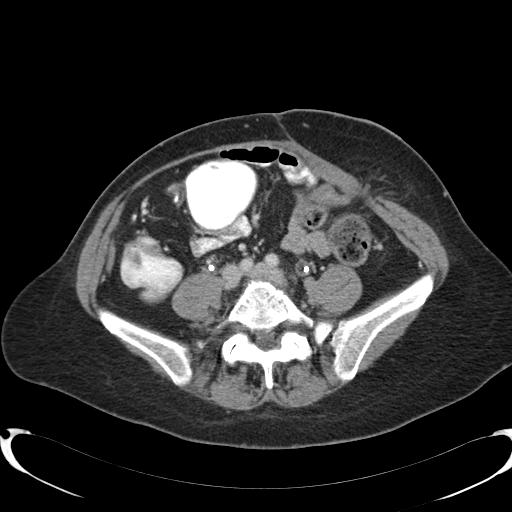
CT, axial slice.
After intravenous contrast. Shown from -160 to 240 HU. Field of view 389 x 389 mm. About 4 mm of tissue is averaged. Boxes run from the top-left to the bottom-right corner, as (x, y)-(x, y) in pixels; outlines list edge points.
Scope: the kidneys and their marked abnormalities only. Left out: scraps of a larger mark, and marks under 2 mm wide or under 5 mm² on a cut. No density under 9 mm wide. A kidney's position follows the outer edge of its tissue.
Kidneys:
This slice is roughly 5 cm below the level of the kidneys and shows no kidney.